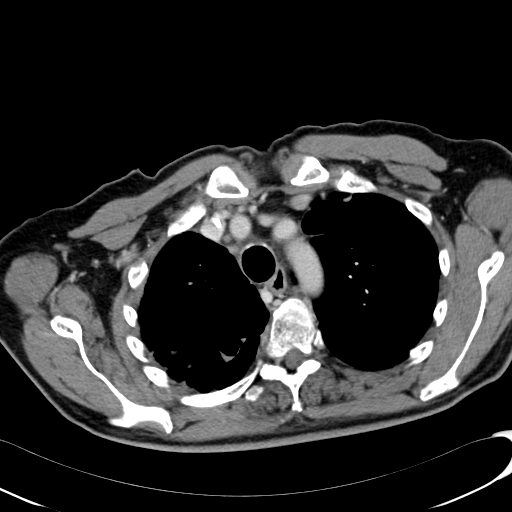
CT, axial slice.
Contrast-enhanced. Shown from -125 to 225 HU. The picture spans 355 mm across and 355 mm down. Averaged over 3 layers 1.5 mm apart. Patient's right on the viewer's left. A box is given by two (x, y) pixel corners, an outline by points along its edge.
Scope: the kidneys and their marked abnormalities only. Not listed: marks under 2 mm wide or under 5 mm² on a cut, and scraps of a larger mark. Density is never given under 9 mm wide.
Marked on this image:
The slice lies above the level of the kidneys, by roughly 21 cm; no kidney tissue is cut.